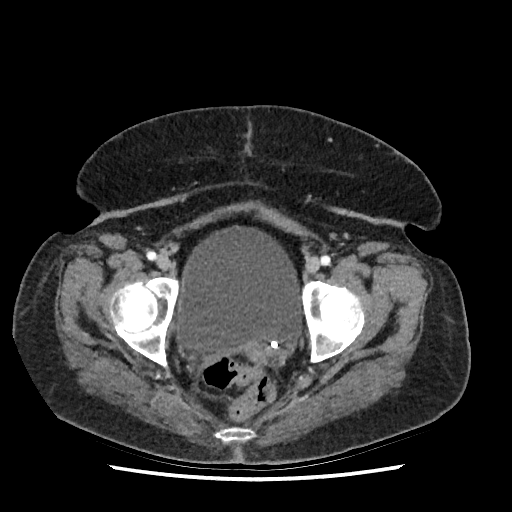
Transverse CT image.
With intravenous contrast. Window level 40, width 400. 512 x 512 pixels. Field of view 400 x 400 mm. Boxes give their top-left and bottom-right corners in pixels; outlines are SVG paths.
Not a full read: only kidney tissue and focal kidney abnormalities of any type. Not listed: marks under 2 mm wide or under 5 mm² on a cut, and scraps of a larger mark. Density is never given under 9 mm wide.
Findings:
This slice is roughly 13 cm below the level of the kidneys and shows no kidney.